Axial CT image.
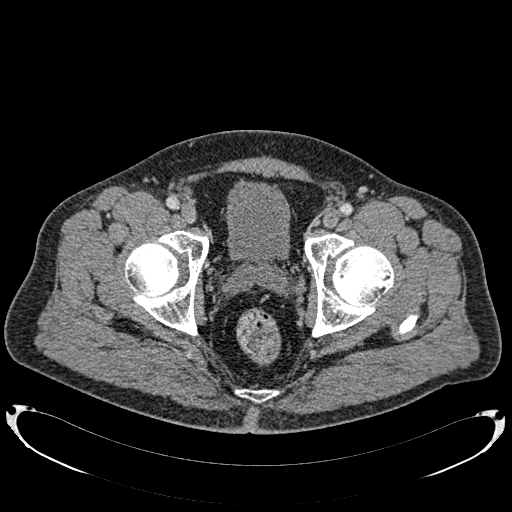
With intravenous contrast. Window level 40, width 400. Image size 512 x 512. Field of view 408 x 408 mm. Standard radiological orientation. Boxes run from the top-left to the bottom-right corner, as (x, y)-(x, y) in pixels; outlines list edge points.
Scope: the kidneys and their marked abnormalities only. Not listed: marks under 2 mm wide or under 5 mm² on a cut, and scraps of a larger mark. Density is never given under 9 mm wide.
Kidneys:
This slice is roughly 13 cm below the level of the kidneys and shows no kidney.